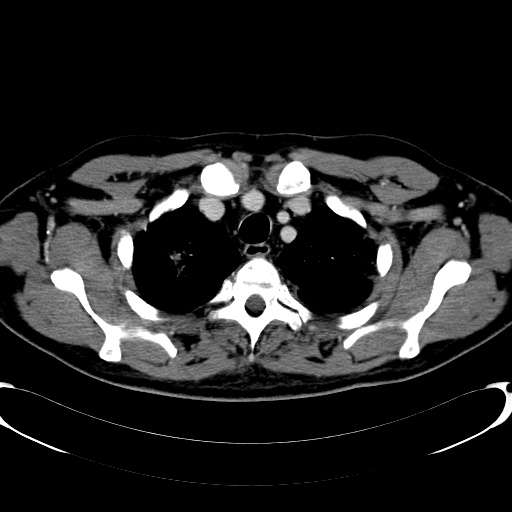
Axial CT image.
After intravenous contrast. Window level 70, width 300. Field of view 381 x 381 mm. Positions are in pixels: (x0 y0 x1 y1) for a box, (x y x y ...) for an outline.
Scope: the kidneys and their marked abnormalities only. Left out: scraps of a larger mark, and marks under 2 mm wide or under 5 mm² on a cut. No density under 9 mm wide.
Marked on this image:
The slice lies above the level of the kidneys, by roughly 21 cm; no kidney tissue is cut.